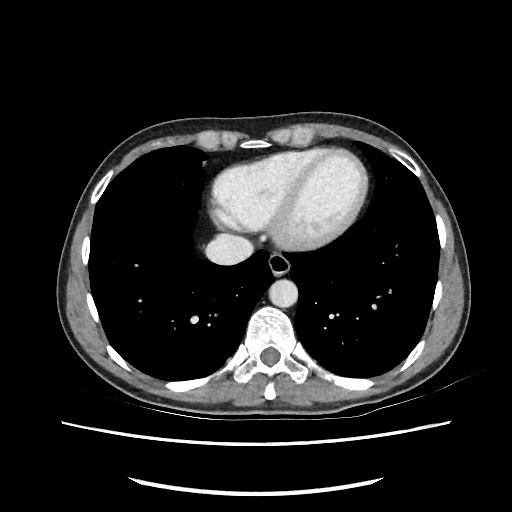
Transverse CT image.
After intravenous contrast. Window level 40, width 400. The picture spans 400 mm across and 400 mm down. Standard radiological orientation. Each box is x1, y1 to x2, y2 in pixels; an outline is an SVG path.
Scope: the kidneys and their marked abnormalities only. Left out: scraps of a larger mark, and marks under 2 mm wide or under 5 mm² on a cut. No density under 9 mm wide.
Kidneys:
No kidney is on this slice, which lies roughly 7 cm above the level of the kidneys.